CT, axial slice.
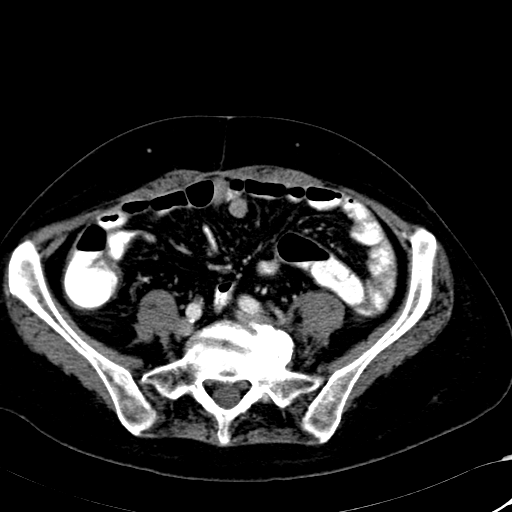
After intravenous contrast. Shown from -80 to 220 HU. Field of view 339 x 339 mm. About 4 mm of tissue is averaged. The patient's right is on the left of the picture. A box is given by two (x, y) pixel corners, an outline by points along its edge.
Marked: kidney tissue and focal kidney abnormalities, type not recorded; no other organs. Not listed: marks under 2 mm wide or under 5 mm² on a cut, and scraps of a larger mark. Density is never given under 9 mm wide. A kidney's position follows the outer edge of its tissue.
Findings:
This slice is roughly 6 cm below the level of the kidney and shows no kidney.